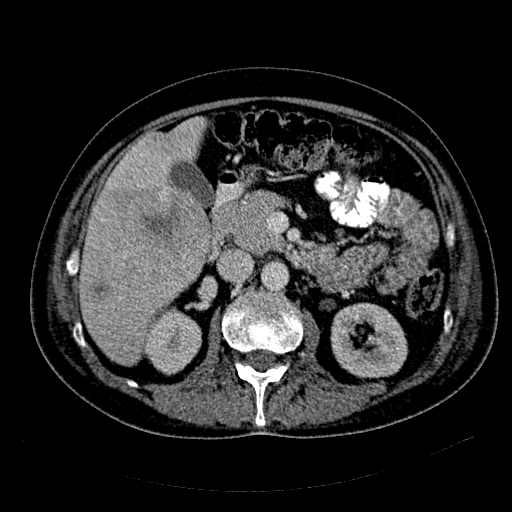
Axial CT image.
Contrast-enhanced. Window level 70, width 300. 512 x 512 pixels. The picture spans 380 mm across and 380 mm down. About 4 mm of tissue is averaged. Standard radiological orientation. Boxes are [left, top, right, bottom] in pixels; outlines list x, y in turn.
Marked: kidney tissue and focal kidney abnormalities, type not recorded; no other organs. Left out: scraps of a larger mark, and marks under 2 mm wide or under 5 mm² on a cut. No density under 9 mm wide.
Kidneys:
Right kidney [146, 305, 203, 376]; the slice crosses its upper pole. Left kidney tissue: [329, 301, 409, 380].
No focal abnormality is marked in either kidney on this image.